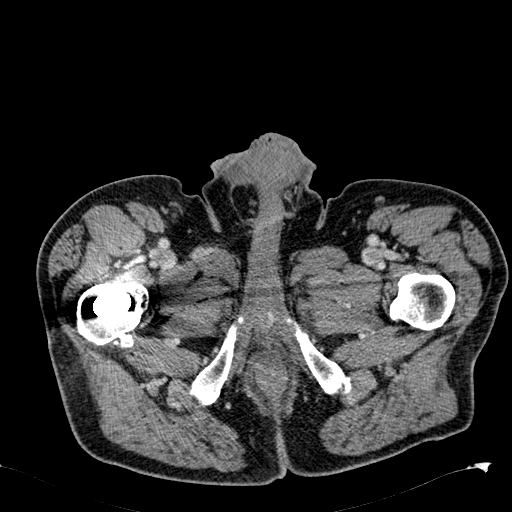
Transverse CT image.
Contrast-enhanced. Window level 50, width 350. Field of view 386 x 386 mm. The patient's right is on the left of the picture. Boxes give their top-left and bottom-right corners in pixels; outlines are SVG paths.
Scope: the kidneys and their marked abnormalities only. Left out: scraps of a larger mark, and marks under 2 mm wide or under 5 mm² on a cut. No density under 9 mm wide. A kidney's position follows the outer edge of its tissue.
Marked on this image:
The slice lies below the level of the kidney, by about 20 cm; no kidney tissue is cut.